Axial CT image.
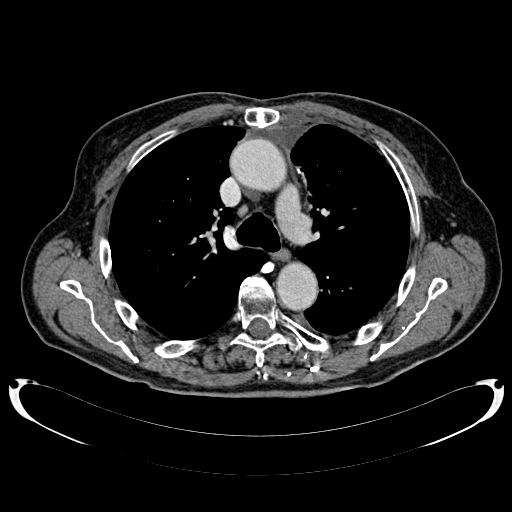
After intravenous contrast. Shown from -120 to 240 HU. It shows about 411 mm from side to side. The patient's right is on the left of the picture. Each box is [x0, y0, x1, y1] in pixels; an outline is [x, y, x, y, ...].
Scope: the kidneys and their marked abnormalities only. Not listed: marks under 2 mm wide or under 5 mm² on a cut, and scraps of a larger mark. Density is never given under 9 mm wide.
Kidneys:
The slice lies above the level of the kidneys, by about 18 cm; no kidney tissue is cut.